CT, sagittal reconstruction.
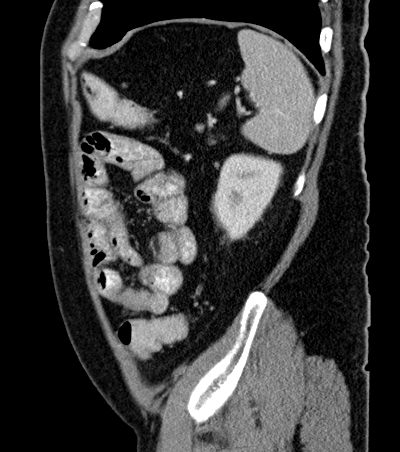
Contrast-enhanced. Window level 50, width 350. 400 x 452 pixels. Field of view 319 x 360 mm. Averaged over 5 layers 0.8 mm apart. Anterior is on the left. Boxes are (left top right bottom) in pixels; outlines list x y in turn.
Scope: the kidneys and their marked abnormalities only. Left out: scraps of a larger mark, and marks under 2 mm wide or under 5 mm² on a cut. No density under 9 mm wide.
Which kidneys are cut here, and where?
The left renal parenchyma is at (212 152 283 242).
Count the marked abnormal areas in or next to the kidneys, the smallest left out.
None.
No focal abnormality is marked in the left kidney on this image.